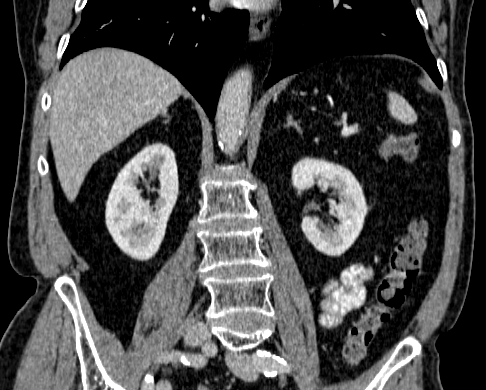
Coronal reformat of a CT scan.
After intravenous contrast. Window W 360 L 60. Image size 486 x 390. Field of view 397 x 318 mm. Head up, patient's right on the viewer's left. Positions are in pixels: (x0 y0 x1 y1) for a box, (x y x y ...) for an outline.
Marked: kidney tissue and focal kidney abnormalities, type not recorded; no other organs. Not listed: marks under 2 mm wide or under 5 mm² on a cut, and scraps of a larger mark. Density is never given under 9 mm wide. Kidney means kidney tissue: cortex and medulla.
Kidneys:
The right renal parenchyma is at (103 139 181 263). Left kidney tissue: (290 156 370 259).
No focal abnormality is marked in either kidney on this image.